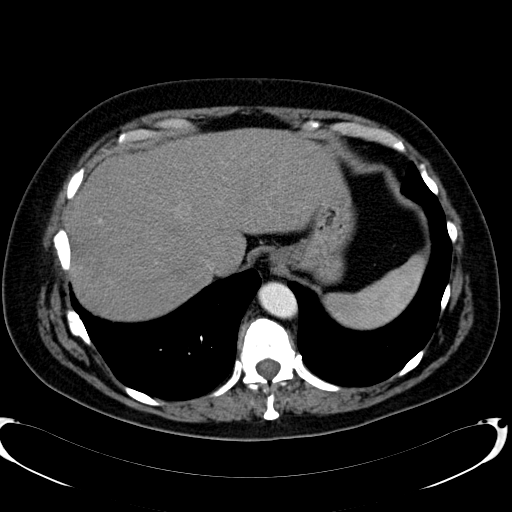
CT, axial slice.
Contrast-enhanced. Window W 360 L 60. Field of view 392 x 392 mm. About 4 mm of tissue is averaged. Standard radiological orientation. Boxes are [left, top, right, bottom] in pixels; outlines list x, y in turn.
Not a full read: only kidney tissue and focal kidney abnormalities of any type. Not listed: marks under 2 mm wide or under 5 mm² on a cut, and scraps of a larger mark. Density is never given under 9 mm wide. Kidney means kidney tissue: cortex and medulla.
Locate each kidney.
The slice lies above the level of the kidneys, by about 6 cm; no kidney tissue is cut.
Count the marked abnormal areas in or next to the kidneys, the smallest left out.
None.